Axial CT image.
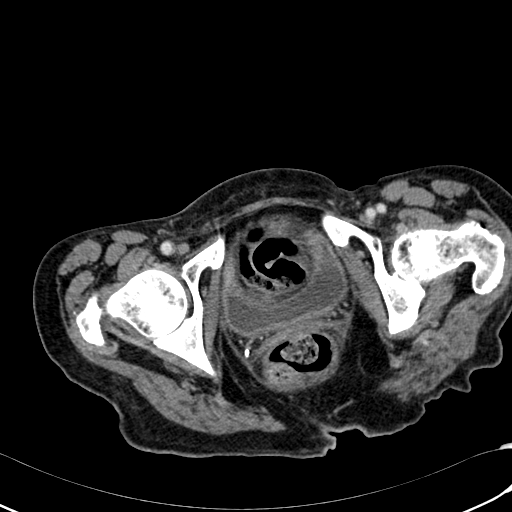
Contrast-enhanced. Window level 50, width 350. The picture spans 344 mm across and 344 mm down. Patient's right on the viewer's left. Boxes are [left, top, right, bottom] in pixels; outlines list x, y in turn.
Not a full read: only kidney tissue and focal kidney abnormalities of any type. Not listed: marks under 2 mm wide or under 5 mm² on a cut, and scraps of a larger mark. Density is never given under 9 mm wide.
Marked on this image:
The slice lies below the level of the kidneys, by roughly 17 cm; no kidney tissue is cut.